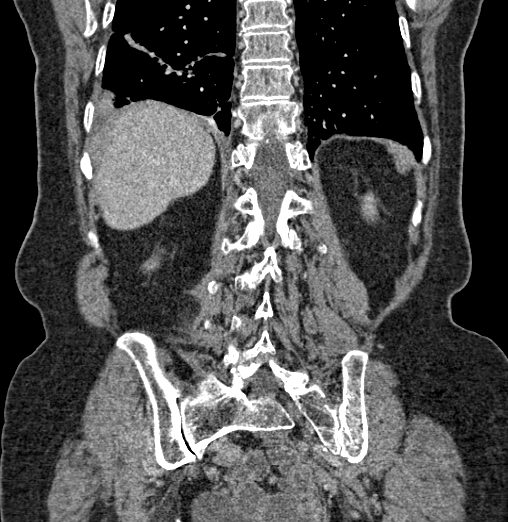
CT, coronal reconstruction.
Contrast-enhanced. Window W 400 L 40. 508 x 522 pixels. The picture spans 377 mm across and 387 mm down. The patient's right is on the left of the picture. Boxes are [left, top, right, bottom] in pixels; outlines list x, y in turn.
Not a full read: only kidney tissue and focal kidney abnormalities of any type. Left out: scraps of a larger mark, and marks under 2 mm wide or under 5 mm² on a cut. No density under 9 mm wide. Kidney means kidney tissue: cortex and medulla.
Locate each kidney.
Right kidney [141, 258, 161, 273]. Left kidney tissue: [361, 193, 378, 224].
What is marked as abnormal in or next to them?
No abnormality is recorded in either kidney on this cut.